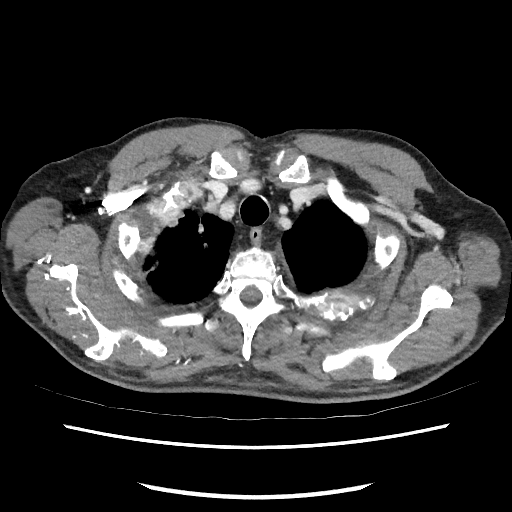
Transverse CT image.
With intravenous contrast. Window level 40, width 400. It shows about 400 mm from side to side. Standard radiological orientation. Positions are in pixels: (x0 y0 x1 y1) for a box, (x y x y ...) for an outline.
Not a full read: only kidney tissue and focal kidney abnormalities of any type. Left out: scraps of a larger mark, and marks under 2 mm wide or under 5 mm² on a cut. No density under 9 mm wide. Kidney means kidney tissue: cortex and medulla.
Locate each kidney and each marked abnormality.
This slice is about 22 cm above the level of the kidneys and shows no kidney.